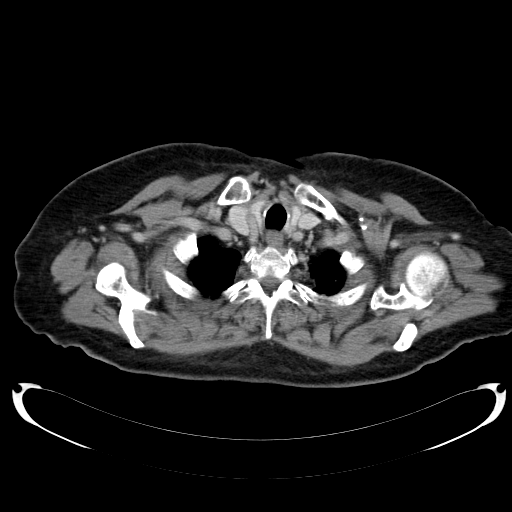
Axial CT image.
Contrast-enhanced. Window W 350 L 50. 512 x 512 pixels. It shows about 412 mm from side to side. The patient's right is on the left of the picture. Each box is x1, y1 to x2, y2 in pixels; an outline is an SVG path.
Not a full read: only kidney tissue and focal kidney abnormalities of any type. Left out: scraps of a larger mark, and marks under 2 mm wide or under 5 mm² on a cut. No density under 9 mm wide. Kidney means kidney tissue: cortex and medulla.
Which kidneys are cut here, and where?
No kidney is on this slice, which lies about 24 cm above the level of the kidneys.
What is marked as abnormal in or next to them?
None.